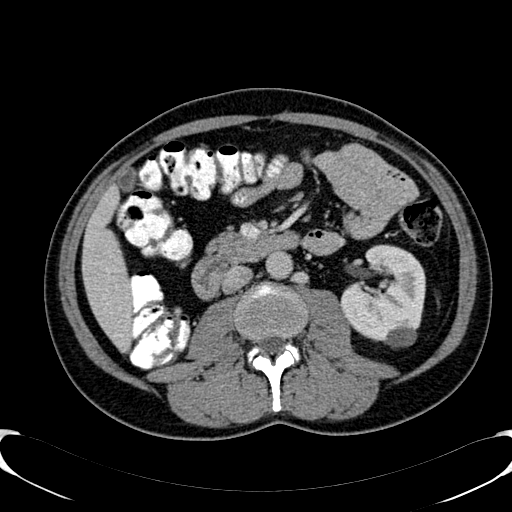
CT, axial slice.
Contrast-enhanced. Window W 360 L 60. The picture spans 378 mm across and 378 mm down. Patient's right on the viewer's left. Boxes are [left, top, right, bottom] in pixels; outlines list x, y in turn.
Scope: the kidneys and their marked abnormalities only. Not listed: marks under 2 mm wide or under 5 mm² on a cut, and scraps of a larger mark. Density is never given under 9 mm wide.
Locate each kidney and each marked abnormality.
The right kidney is absent. Left kidney tissue: outline [373, 245, 394, 246, 408, 252, 418, 260, 425, 273, 423, 313, 418, 327, 416, 329, 406, 326, 400, 326, 391, 330, 387, 335, 385, 341, 377, 341, 367, 337, 356, 330, 347, 319, 341, 304, 342, 295, 350, 287, 357, 286, 375, 298, 381, 296, 395, 282, 395, 277, 389, 270, 385, 268, 374, 269, 366, 261, 365, 250, 369, 246], at the level of its interpolar region.
25 by 16 mm abnormality of the left kidney, posterior part, at [384, 325, 419, 349]; mean about 25 HU, darker than the nearby kidney tissue (about 145 HU).